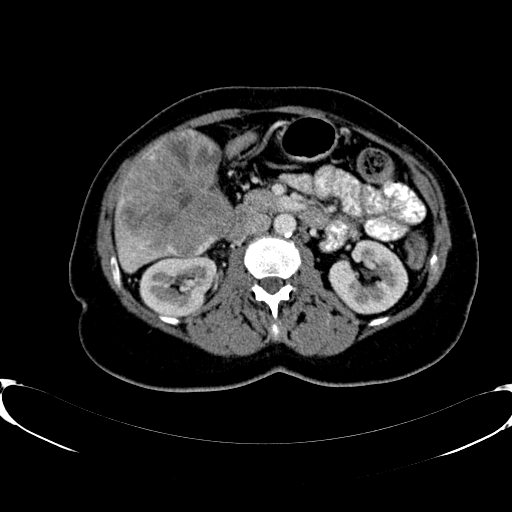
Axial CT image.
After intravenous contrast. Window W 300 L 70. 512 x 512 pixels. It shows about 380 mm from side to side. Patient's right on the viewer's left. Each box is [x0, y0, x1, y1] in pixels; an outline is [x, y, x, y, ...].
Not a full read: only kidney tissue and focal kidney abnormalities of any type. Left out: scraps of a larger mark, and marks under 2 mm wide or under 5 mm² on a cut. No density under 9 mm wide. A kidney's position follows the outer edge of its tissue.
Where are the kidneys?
The right renal parenchyma is at [138, 255, 219, 320]. Left kidney [327, 238, 410, 316], at the level of its mid portion.
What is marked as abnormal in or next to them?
No focal abnormality is marked in either kidney on this image.